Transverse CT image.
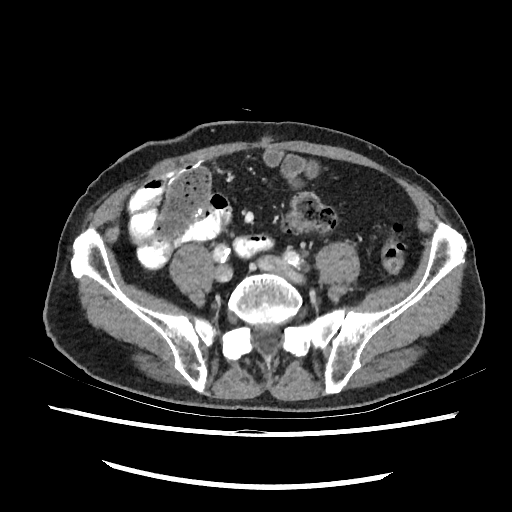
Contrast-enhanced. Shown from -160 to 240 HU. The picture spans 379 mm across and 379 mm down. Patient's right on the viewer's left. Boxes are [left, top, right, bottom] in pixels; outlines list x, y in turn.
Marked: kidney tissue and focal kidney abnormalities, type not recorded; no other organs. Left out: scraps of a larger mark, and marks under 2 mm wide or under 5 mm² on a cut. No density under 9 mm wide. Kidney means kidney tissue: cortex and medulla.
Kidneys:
No kidney is on this slice, which lies about 7 cm below the level of the kidneys.